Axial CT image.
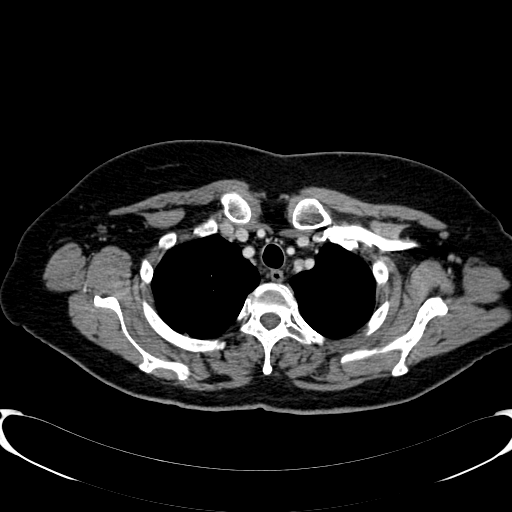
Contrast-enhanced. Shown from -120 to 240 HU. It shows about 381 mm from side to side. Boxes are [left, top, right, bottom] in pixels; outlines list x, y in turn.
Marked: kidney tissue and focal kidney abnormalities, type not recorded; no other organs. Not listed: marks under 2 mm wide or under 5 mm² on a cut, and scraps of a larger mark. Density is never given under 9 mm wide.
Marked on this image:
The slice lies above the level of the kidneys, by roughly 25 cm; no kidney tissue is cut.